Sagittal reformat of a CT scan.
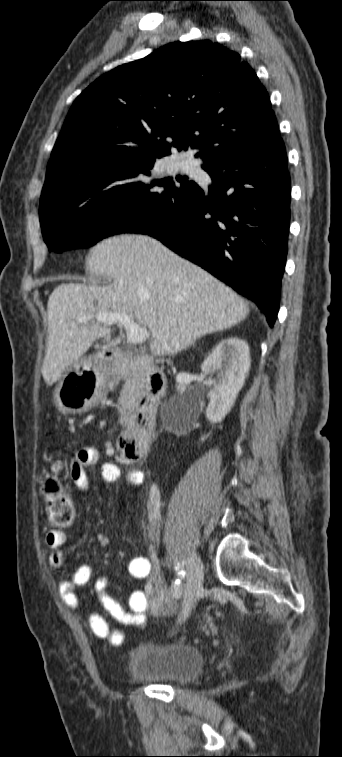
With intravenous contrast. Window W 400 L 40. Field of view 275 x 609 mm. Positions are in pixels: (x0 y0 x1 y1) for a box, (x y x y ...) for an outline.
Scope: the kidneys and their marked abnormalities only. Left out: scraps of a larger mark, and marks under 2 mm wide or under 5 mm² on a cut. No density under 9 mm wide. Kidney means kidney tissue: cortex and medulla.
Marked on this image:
Right kidney tissue: outline (226 337 239 337 249 345 250 367 249 371 244 375 246 377 236 398 234 405 222 421 213 425 208 417 210 394 209 379 207 375 201 374 201 364 206 356 213 351 213 349 218 343 222 345 220 349 223 354 230 354 235 349 235 348 232 345 226 345 221 340).
| Finding and side | Description | Size on this cut | Attenuation | Position |
|---|---|---|---|---|
| abnormality, right kidney | upper third | 13 by 10 mm | average density 30 HU, hypodense to the adjacent parenchyma (85 HU) | (219 340 236 355) |
| abnormality, right kidney | smaller than 5 mm in this plane | - | - | (243 372 248 377) |